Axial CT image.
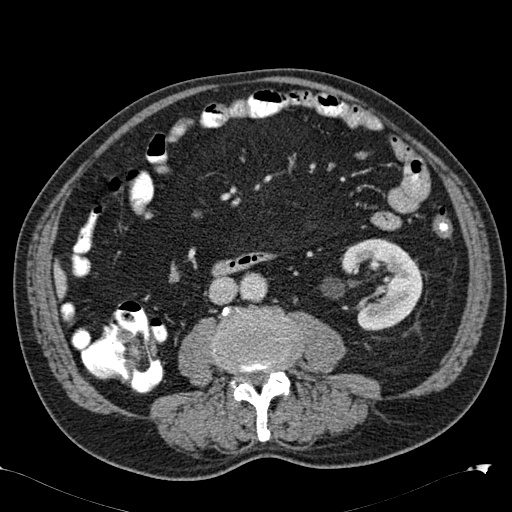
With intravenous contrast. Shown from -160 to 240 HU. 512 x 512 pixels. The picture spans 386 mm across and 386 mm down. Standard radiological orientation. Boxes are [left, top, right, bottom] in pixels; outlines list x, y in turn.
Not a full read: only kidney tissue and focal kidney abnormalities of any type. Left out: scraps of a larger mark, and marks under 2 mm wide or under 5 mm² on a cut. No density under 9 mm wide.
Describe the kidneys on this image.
The right renal fossa holds no kidney. Left kidney [340, 238, 424, 332], cut through its middle third.
No lesion is recorded in the left kidney on this cut.